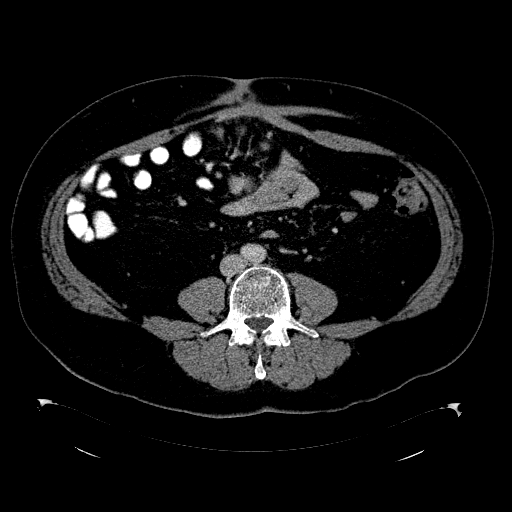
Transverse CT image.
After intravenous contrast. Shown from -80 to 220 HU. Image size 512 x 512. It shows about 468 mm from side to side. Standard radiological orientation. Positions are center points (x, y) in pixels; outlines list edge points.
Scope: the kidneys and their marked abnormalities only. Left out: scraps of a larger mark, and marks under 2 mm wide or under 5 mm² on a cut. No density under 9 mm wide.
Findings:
The slice lies below the level of the kidneys, by about 3 cm; no kidney tissue is cut.